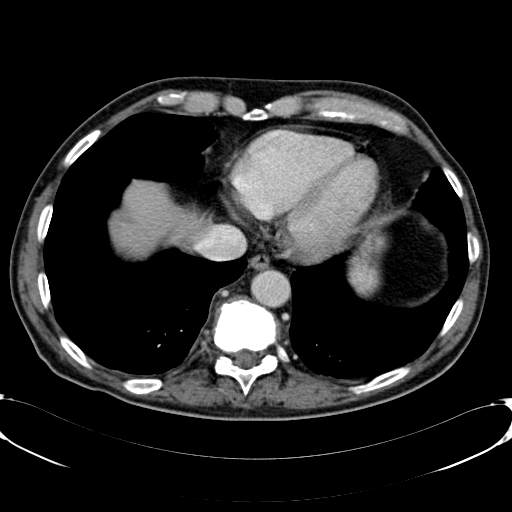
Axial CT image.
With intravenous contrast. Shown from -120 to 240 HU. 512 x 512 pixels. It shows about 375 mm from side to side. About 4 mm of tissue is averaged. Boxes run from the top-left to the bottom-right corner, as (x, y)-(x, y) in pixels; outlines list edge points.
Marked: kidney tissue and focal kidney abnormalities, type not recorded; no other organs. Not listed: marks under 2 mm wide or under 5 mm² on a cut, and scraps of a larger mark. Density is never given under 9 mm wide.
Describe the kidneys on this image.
The slice lies above the level of the kidneys, by about 6 cm; no kidney tissue is cut.